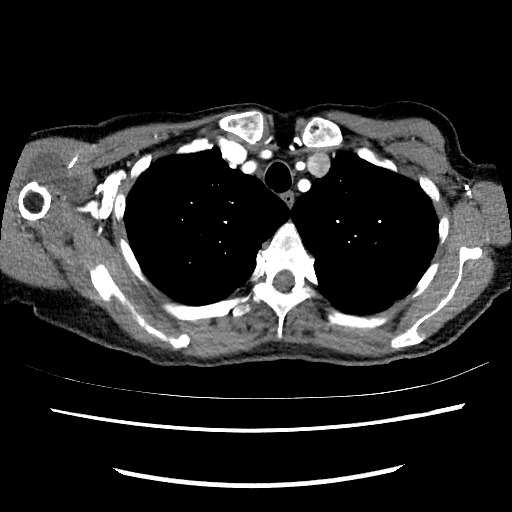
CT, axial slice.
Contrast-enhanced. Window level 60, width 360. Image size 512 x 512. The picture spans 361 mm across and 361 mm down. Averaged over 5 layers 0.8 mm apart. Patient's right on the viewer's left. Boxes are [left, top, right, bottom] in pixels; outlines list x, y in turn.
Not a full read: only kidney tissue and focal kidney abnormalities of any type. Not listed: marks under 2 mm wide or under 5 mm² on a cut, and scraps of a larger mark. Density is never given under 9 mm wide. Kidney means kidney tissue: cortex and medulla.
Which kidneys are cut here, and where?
This slice is about 18 cm above the level of the kidneys and shows no kidney.
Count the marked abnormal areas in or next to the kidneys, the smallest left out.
None.